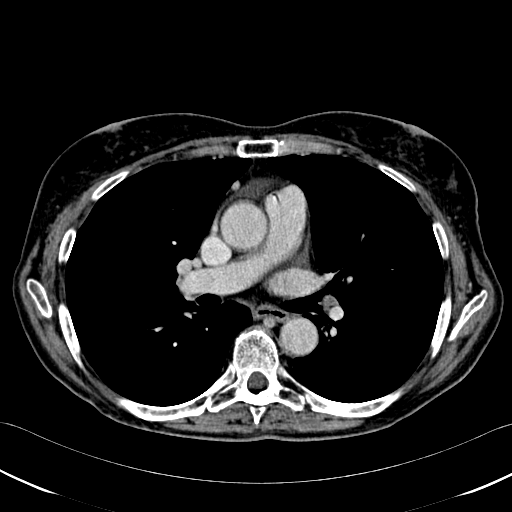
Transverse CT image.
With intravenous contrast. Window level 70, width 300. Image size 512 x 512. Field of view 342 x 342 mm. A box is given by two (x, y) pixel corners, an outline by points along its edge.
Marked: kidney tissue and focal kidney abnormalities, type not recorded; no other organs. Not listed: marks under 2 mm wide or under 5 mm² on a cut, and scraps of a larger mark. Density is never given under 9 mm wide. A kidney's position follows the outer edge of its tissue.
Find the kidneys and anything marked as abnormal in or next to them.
No kidney is on this slice, which lies roughly 14 cm above the level of the kidneys.